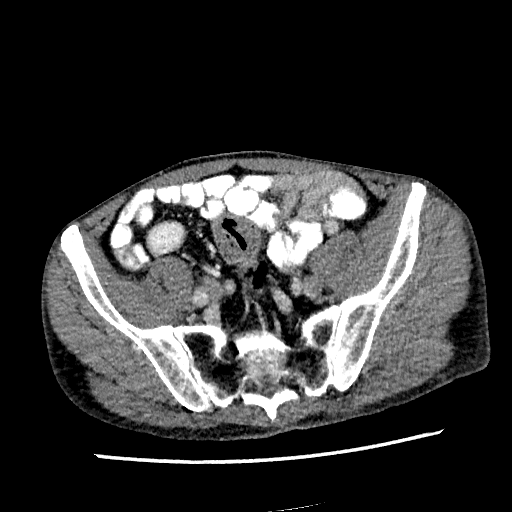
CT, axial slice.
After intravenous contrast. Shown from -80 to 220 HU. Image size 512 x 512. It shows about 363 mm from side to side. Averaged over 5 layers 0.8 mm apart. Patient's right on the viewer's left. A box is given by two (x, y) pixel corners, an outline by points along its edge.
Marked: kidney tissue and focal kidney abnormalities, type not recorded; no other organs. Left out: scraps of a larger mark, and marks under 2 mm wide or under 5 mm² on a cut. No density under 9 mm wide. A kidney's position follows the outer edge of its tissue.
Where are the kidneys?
No kidney is on this slice, which lies roughly 7 cm below the level of the kidneys.
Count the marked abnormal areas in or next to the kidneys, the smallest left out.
None.